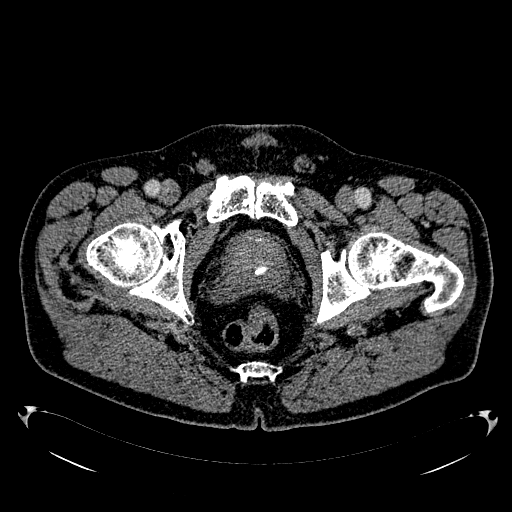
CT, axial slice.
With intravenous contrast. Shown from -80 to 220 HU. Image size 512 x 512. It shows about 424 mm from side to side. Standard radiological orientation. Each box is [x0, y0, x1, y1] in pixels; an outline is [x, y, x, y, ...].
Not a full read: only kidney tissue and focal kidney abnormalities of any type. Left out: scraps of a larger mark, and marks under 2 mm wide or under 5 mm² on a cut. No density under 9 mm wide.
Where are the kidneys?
The slice lies below the level of the kidney, by roughly 19 cm; no kidney tissue is cut.
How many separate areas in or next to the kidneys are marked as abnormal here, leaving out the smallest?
None.